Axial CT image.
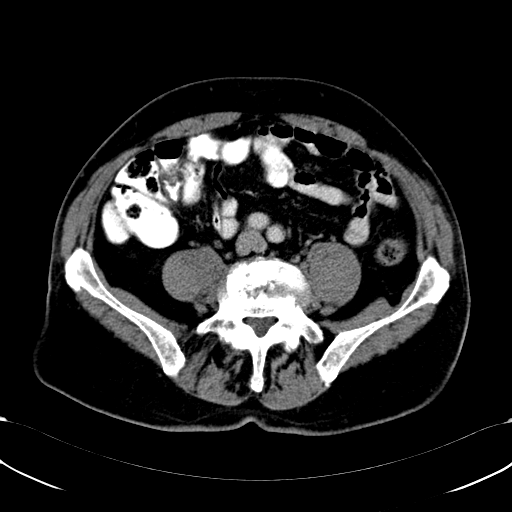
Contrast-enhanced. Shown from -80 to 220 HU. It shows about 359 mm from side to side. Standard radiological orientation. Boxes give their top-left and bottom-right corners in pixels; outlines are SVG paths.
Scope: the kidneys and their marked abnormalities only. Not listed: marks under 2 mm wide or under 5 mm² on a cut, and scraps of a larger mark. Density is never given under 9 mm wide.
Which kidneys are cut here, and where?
No kidney is on this slice, which lies about 3 cm below the level of the kidneys.
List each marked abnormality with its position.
None.